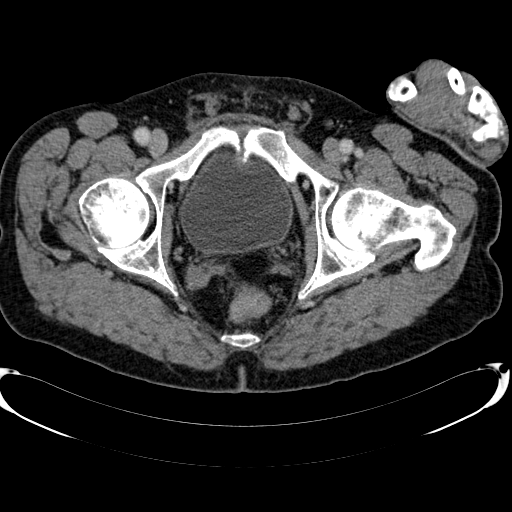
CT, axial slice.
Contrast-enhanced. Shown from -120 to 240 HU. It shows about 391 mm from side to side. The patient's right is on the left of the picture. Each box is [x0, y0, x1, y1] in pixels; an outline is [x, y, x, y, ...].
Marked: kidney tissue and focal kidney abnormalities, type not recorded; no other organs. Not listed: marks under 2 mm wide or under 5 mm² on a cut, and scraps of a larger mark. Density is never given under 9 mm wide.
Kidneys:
This slice is about 17 cm below the level of the kidneys and shows no kidney.